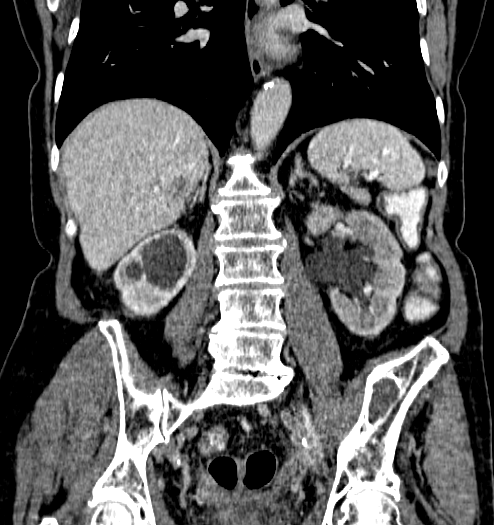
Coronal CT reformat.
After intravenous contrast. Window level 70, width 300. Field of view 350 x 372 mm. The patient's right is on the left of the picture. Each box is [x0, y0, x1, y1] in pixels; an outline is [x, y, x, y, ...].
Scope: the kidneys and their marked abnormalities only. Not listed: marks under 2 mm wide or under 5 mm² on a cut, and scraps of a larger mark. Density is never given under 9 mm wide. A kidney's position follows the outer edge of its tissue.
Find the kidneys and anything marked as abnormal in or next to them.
The right renal parenchyma is at [111, 229, 198, 319]. Left kidney [306, 201, 407, 340].
| Finding | Site and notes | Size | Density | Location |
|---|---|---|---|---|
| abnormality, right kidney | lateral part | 11 x 5 mm | - | [121, 306, 137, 320] |